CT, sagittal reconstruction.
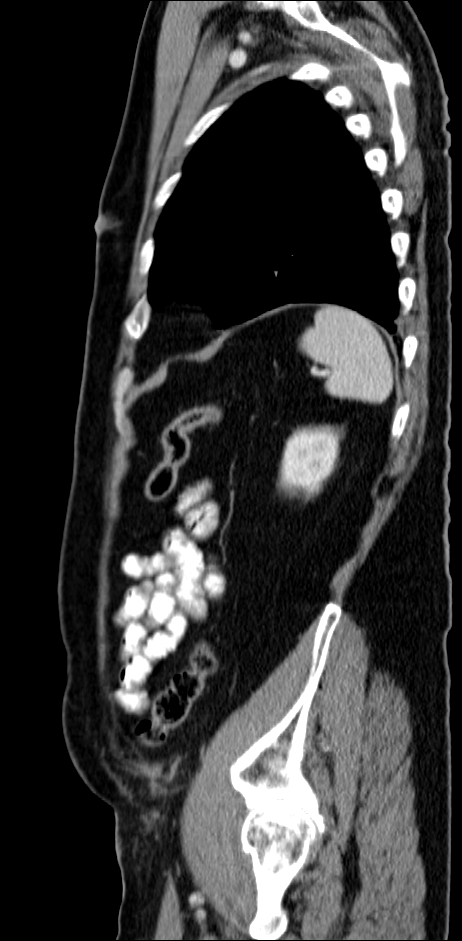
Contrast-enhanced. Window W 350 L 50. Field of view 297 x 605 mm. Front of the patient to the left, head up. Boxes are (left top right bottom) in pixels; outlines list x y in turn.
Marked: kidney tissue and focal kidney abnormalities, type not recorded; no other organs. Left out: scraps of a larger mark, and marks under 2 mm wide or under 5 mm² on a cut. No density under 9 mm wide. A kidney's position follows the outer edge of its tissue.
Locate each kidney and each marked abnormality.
Left kidney tissue: outline (308 432 324 432 333 436 337 440 338 454 333 466 320 486 293 486 291 488 282 488 282 456 287 444 295 436).
The left kidney shows no marked focal abnormality here.